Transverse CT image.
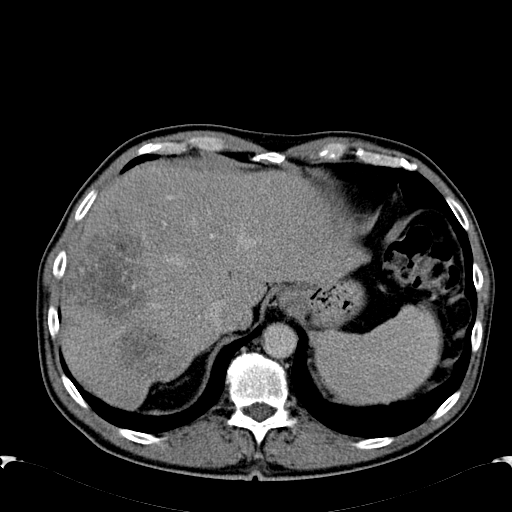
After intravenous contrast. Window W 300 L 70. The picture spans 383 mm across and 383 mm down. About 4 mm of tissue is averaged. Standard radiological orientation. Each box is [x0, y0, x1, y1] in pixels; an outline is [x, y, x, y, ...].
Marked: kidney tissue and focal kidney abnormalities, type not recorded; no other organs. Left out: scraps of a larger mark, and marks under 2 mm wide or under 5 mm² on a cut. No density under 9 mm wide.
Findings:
This slice is less than 3 cm above the level of the kidneys and shows no kidney.